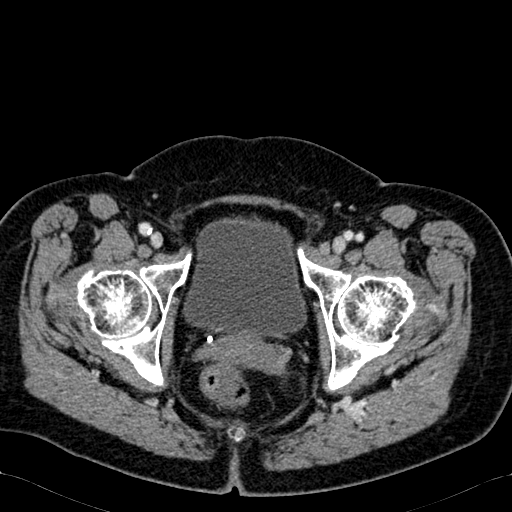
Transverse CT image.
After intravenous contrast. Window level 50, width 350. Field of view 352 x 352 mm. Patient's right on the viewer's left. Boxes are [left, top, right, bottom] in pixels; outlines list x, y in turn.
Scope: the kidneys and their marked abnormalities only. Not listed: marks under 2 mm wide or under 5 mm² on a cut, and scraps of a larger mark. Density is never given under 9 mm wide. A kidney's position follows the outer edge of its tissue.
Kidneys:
No kidney is on this slice, which lies about 16 cm below the level of the kidney.